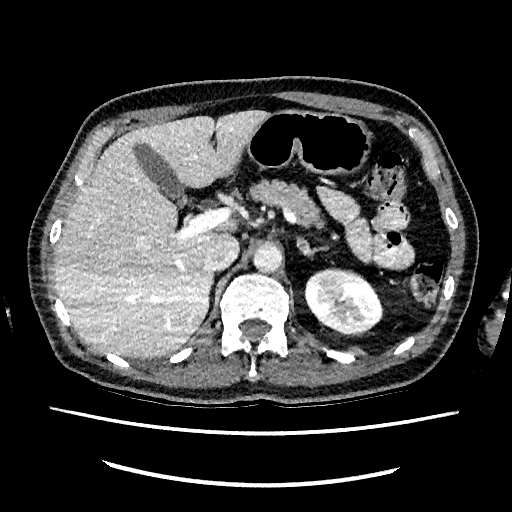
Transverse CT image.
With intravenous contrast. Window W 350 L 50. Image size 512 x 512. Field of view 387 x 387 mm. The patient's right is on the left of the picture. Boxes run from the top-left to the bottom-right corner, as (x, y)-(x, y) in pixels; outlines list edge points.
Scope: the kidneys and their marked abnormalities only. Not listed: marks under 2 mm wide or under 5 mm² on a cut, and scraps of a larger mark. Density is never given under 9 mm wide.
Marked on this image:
No right kidney on this image. Left kidney (304, 267)-(384, 336), at the level of its upper third.
No focal abnormality is marked in the left kidney on this image.